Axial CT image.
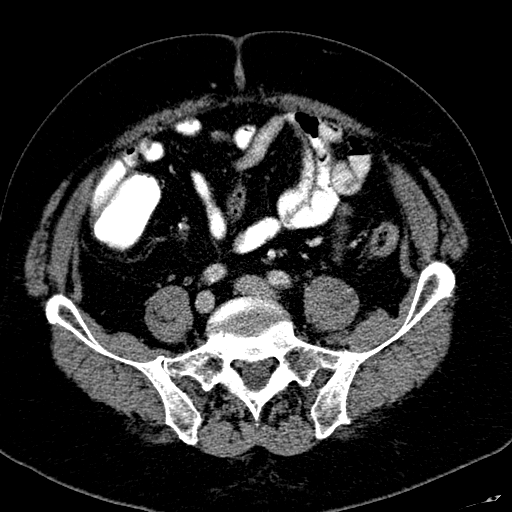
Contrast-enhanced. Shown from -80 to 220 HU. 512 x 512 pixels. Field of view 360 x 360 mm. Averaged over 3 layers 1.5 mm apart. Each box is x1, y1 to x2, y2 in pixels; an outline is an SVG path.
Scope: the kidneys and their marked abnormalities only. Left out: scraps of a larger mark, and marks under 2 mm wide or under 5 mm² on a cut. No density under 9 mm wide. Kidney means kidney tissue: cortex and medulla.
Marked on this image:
No kidney is on this slice, which lies roughly 6 cm below the level of the kidneys.